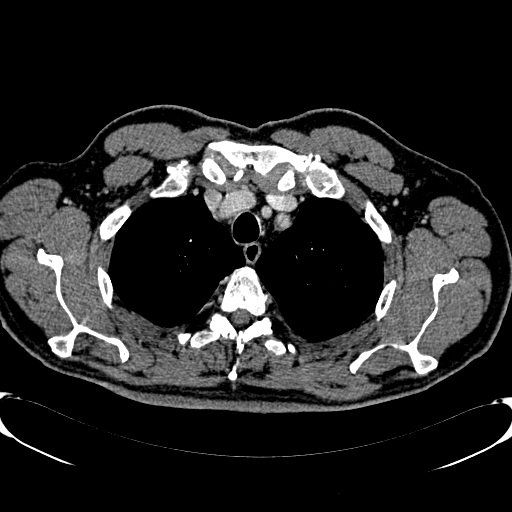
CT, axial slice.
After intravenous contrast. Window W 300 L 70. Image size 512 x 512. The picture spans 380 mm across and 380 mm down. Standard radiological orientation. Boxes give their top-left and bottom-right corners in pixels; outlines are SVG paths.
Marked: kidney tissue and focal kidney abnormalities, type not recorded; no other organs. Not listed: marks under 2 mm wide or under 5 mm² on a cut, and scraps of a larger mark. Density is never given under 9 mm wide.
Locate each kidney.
The slice lies above the level of the kidneys, by roughly 24 cm; no kidney tissue is cut.
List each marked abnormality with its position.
None.